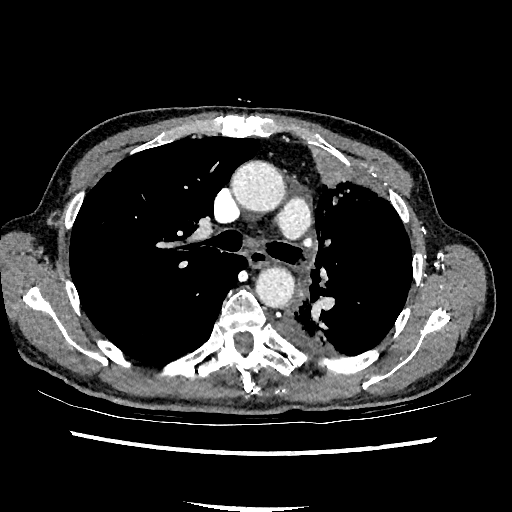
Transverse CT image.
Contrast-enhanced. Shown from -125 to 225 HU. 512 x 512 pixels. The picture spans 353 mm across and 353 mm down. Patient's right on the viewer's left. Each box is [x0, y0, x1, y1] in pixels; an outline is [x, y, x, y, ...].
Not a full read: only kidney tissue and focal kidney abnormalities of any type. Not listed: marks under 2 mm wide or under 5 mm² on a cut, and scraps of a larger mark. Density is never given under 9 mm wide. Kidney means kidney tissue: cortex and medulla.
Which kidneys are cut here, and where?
The slice lies above the level of the kidneys, by about 15 cm; no kidney tissue is cut.
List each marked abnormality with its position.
None.